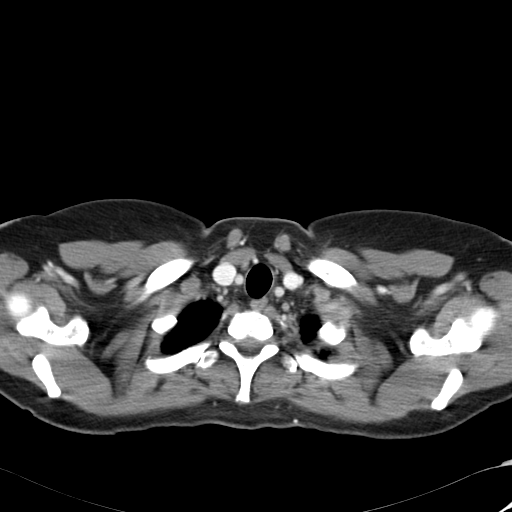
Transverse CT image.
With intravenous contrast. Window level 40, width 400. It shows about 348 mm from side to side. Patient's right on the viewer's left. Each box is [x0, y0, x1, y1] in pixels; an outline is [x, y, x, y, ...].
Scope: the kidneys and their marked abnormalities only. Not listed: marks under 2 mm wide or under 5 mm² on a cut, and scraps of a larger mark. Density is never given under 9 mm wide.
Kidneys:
No kidney is on this slice, which lies roughly 25 cm above the level of the kidneys.